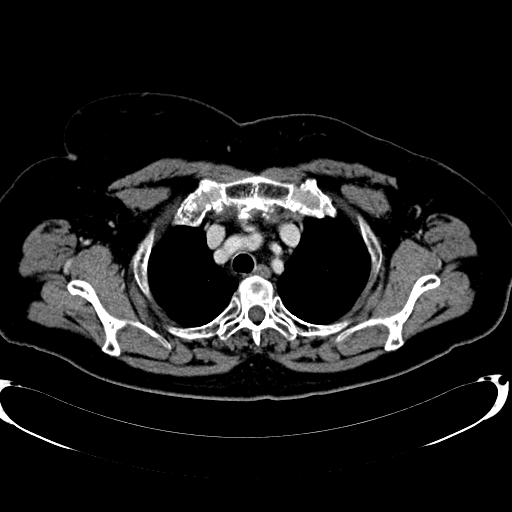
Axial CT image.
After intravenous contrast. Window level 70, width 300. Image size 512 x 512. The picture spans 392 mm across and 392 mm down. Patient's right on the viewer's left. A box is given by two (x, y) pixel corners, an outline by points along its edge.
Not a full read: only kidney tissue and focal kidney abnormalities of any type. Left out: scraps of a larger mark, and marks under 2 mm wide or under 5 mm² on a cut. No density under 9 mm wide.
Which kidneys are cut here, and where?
No kidney is on this slice, which lies about 19 cm above the level of the kidneys.
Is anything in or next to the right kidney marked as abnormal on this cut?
No.
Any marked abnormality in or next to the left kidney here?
No.